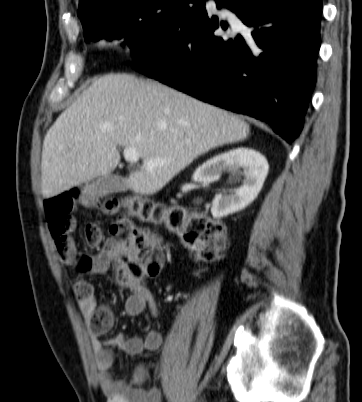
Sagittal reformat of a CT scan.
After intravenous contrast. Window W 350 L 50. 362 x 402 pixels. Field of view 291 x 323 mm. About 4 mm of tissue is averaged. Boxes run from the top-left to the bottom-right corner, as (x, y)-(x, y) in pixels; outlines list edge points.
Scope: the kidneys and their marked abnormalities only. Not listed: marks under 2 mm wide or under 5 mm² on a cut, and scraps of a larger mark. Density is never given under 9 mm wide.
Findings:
Right kidney tissue: (192, 146)-(271, 220).
No abnormality is recorded in the right kidney on this cut.